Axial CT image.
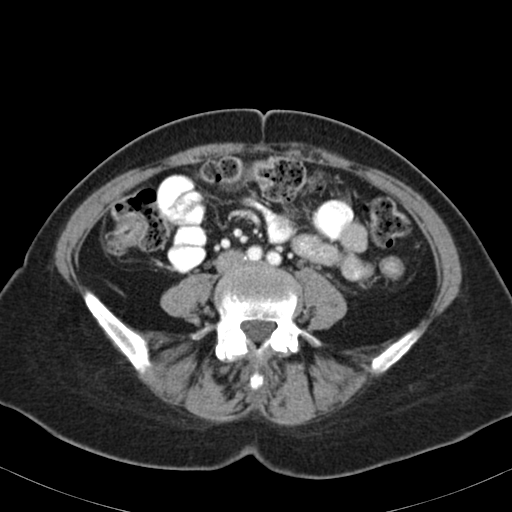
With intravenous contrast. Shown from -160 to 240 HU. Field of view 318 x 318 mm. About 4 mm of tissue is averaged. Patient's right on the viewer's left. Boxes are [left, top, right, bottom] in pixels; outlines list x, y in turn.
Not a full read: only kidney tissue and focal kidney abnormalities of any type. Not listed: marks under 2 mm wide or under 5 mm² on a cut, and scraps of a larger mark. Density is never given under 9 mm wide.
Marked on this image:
No kidney is on this slice, which lies roughly 5 cm below the level of the kidneys.